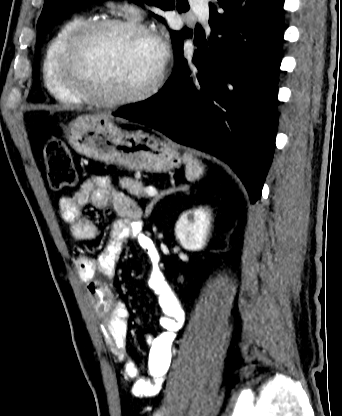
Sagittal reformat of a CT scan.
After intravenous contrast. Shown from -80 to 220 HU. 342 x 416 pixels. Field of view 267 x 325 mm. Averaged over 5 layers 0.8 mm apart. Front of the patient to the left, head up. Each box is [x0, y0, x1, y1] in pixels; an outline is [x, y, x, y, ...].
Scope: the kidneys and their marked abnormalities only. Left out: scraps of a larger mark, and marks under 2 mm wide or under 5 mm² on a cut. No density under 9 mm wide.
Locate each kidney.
The left renal parenchyma is at [173, 206, 215, 253].
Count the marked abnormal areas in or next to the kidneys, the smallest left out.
None.
No focal abnormality is marked in the left kidney on this image.